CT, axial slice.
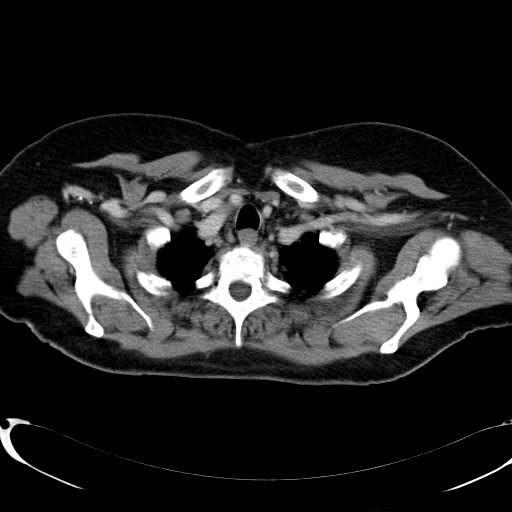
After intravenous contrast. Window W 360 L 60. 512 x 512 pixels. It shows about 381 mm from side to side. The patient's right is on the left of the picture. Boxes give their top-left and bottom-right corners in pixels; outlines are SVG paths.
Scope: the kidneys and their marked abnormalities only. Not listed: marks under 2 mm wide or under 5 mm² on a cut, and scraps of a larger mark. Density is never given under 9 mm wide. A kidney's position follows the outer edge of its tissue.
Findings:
This slice is roughly 23 cm above the level of the kidneys and shows no kidney.